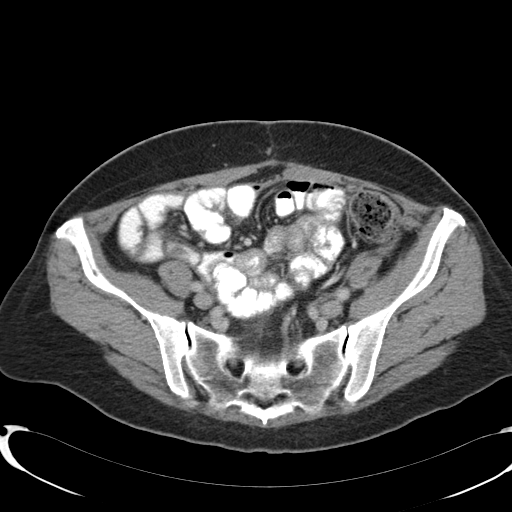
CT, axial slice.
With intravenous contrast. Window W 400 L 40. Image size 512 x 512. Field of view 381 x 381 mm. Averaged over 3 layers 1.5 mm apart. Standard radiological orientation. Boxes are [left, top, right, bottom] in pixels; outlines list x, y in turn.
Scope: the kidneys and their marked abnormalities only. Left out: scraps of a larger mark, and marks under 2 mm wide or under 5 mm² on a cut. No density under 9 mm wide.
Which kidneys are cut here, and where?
No kidney is on this slice, which lies roughly 7 cm below the level of the kidneys.
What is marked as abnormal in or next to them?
None.